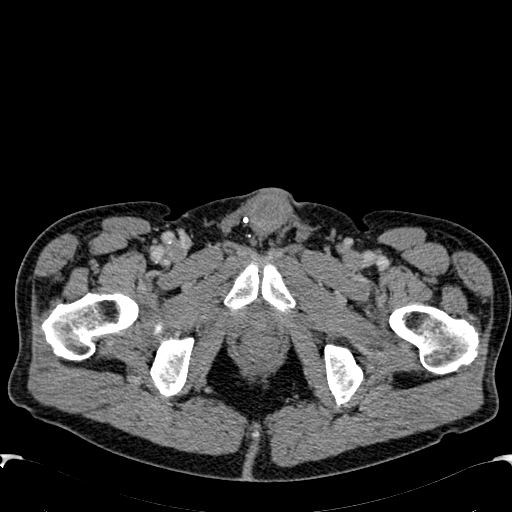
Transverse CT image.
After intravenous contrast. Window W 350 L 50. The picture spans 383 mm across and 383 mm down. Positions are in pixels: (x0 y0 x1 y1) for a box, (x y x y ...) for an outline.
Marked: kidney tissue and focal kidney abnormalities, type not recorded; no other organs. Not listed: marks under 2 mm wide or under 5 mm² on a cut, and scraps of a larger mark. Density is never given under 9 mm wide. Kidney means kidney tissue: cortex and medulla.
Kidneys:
The slice lies below the level of the kidneys, by about 21 cm; no kidney tissue is cut.